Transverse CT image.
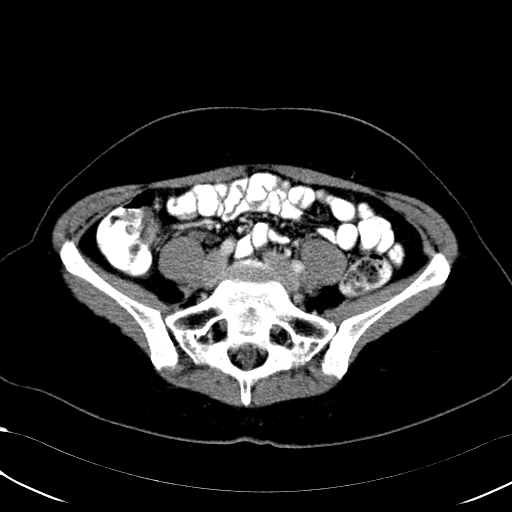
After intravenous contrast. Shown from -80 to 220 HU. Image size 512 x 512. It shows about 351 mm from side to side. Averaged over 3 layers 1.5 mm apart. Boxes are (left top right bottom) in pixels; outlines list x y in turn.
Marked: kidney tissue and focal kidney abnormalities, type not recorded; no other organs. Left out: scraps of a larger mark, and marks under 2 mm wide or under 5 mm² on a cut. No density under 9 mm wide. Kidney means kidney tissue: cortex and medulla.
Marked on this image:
The slice lies below the level of the kidneys, by about 6 cm; no kidney tissue is cut.